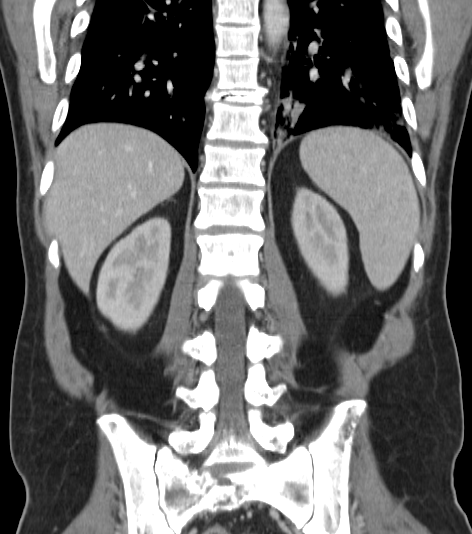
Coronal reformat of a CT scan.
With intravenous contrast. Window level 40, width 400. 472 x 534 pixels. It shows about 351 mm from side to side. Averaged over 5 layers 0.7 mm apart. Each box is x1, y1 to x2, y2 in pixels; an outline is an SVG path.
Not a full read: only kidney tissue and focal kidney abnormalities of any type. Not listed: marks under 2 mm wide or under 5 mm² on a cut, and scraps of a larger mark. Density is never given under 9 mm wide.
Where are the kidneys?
Right kidney x1=94 y1=214 x2=173 y2=334. Left kidney x1=290 y1=185 x2=352 y2=298.
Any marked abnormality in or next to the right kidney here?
No. No abnormality is recorded in the right kidney on this cut.
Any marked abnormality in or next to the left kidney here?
No. No abnormality is recorded in the left kidney on this cut.